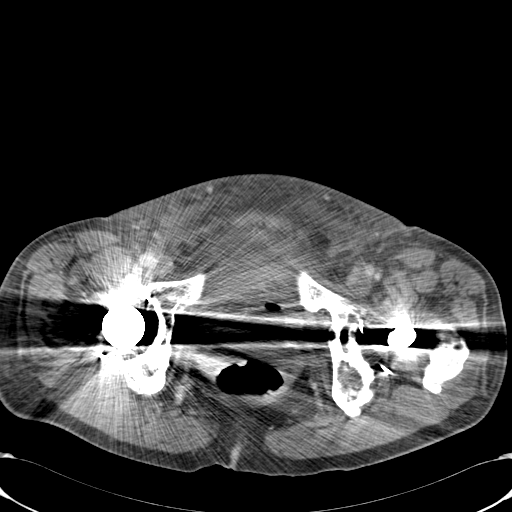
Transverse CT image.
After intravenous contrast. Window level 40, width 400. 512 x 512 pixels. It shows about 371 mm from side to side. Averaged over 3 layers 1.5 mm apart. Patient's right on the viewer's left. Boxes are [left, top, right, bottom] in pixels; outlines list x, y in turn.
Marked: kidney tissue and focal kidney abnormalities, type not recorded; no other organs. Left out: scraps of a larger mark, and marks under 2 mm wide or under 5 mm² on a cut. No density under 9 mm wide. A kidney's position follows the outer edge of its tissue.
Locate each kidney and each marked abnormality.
No kidney is on this slice, which lies about 16 cm below the level of the kidneys.